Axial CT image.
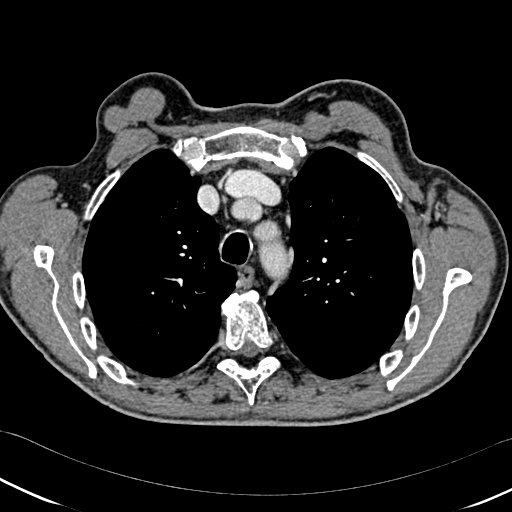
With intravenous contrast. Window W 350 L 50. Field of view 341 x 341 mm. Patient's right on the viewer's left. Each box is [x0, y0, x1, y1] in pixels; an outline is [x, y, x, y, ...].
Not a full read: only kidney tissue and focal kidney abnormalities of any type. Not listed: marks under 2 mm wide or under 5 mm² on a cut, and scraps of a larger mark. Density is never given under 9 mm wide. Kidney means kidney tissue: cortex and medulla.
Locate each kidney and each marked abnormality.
This slice is roughly 18 cm above the level of the kidneys and shows no kidney.